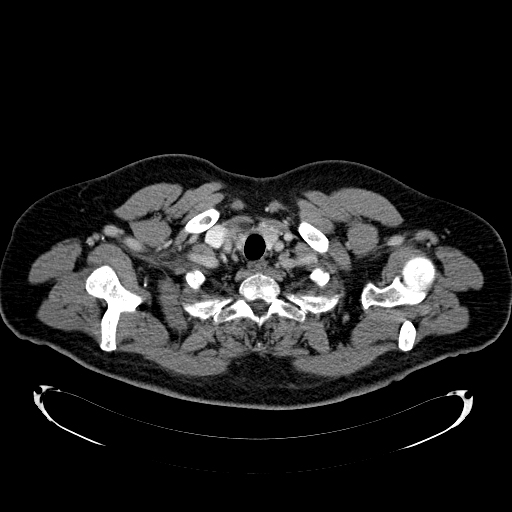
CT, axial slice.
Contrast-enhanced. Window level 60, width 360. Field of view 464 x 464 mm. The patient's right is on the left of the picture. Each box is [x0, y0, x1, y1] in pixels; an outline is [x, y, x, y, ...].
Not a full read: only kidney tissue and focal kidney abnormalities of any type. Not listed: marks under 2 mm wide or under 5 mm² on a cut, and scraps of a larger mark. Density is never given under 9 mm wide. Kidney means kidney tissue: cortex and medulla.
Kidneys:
This slice is roughly 27 cm above the level of the kidneys and shows no kidney.